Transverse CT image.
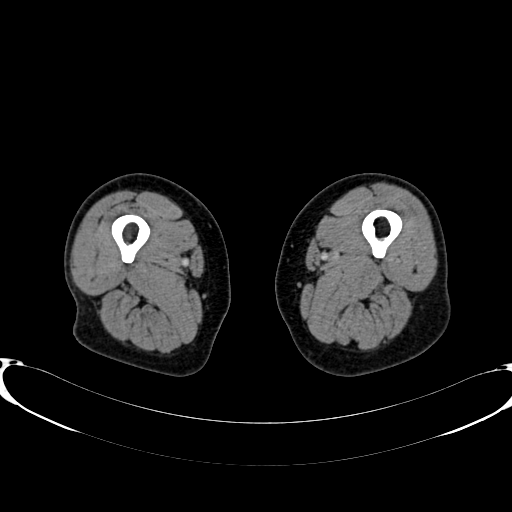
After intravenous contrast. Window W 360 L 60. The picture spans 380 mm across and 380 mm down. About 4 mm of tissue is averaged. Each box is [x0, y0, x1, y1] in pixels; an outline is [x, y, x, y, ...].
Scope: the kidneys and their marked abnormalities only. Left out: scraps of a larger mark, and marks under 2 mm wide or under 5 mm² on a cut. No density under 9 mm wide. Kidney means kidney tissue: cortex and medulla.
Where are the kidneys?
This slice is roughly 36 cm below the level of the kidneys and shows no kidney.
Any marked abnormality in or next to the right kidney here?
No.
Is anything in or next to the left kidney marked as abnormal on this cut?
No.